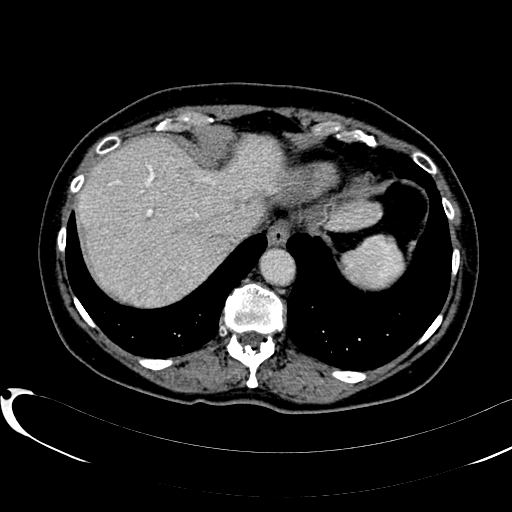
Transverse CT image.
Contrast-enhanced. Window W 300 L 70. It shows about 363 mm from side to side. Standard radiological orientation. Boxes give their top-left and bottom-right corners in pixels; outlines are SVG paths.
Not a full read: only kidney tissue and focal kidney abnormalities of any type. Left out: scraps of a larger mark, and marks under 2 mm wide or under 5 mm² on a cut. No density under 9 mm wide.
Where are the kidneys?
This slice is roughly 4 cm above the level of the kidneys and shows no kidney.
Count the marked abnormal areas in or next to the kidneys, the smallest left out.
None.